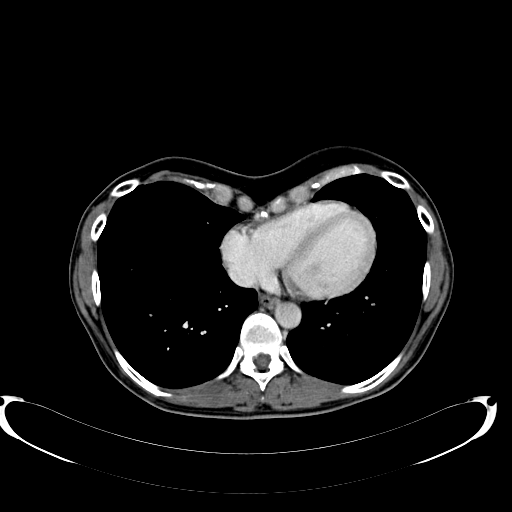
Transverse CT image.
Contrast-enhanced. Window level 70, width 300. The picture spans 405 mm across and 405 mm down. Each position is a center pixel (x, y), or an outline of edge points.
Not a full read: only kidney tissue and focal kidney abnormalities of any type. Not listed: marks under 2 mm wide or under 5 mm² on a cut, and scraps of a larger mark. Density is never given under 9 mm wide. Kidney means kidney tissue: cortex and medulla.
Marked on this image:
No kidney is on this slice, which lies roughly 7 cm above the level of the kidney.